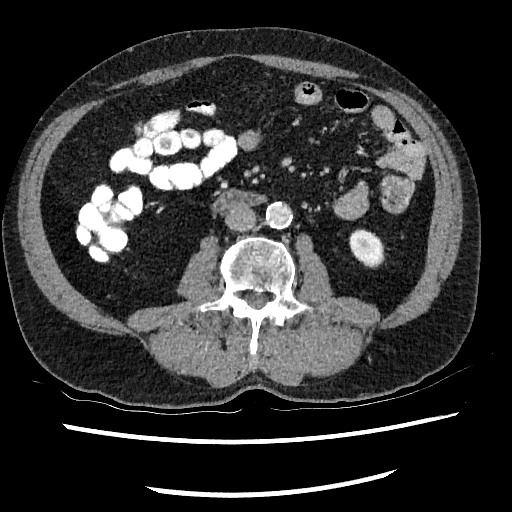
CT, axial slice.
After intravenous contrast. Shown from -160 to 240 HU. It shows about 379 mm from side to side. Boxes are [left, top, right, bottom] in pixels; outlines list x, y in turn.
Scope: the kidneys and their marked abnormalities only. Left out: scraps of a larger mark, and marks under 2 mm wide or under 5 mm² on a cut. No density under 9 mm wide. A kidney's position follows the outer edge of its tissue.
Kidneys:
This cut lies at the very end of the right kidney. Left kidney [348, 228, 384, 268], cut through its lower third.